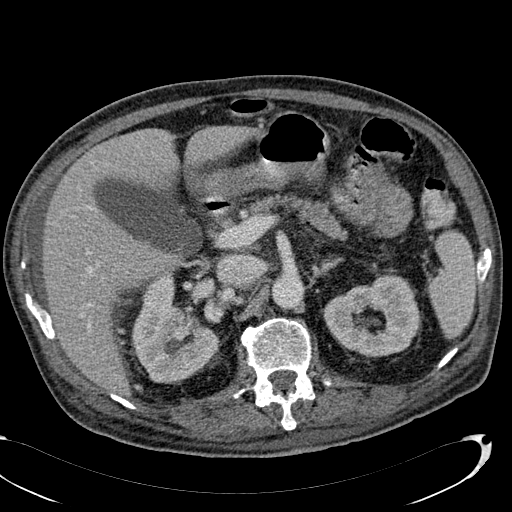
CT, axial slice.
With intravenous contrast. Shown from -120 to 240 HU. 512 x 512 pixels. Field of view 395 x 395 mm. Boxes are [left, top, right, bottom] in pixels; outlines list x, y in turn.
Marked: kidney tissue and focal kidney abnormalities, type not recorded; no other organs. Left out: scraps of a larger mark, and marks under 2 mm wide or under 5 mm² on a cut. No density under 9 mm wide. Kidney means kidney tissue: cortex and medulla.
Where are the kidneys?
Right kidney tissue: [130, 269, 221, 385]. The left renal parenchyma is at [322, 274, 422, 358].
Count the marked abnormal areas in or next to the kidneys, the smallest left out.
None to list on this cut.
No lesion is recorded in the left kidney on this cut.